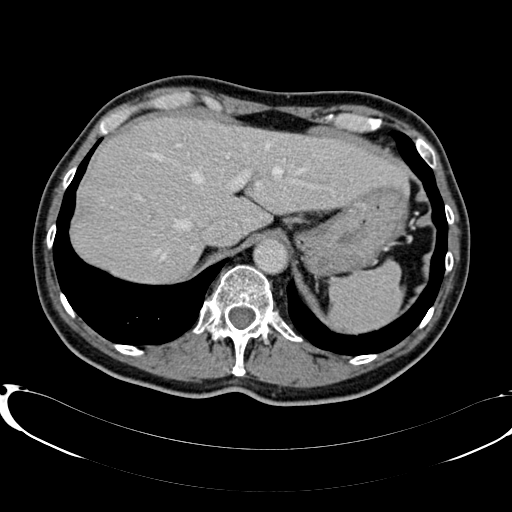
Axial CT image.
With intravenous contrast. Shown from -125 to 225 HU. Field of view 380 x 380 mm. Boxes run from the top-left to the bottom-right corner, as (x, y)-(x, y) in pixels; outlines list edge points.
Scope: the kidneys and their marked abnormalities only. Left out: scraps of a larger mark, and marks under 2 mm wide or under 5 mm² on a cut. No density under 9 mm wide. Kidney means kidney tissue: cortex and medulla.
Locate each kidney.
No kidney is on this slice, which lies about 6 cm above the level of the kidney.
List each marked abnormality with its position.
None.